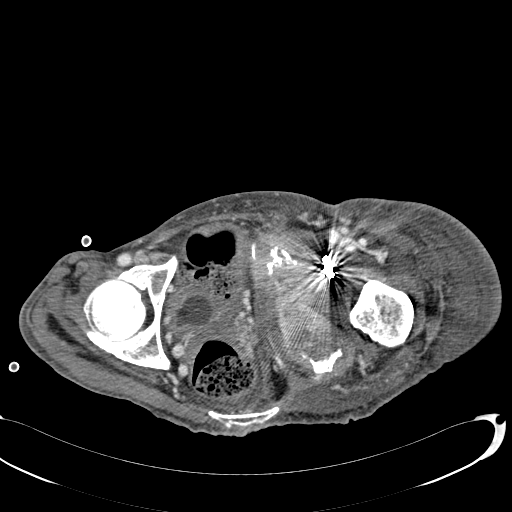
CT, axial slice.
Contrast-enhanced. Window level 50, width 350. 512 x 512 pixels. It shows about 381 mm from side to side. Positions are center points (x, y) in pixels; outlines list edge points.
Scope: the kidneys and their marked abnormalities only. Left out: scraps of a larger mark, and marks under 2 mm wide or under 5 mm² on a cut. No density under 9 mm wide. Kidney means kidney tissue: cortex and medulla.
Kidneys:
This slice is about 12 cm below the level of the kidney and shows no kidney.